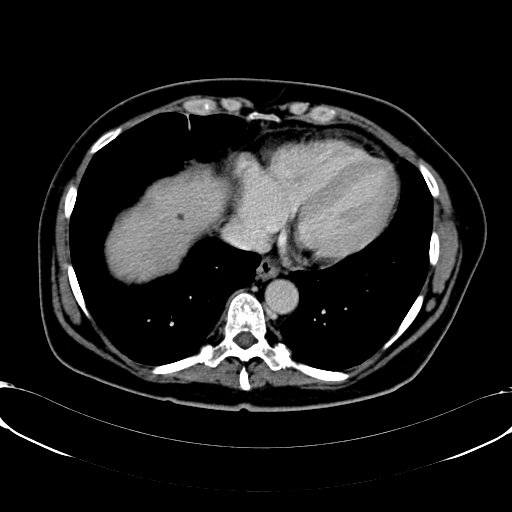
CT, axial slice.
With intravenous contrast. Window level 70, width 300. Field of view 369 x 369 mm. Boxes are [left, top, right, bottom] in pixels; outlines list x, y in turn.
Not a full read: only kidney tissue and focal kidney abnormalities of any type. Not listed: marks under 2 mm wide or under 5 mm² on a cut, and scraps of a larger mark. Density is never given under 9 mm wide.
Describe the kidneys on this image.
The slice lies above the level of the kidneys, by roughly 6 cm; no kidney tissue is cut.